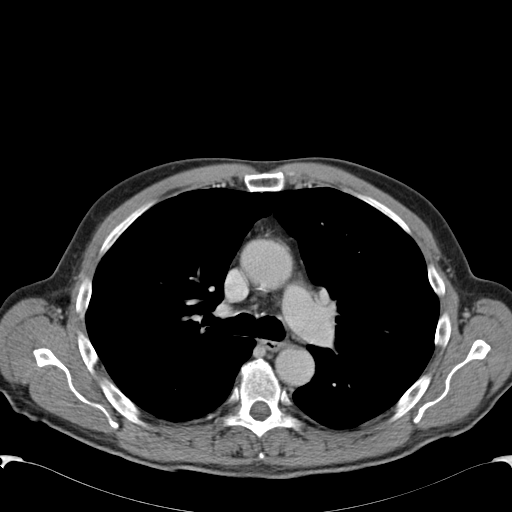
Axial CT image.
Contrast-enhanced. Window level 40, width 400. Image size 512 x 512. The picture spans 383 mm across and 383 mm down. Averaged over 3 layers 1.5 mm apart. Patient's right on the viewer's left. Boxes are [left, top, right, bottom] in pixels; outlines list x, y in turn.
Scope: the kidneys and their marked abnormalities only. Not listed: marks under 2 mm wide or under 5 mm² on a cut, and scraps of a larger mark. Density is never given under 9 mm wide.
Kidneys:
This slice is about 15 cm above the level of the kidneys and shows no kidney.